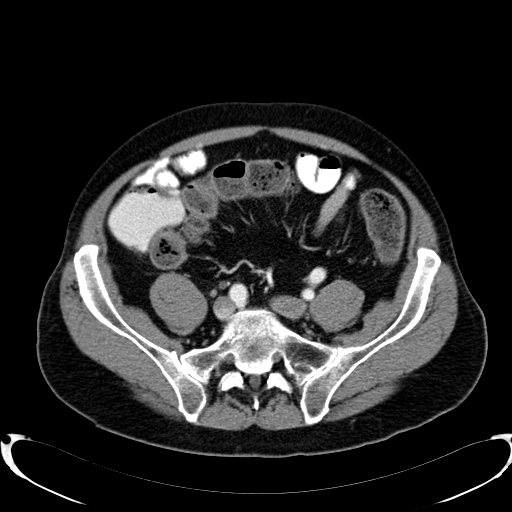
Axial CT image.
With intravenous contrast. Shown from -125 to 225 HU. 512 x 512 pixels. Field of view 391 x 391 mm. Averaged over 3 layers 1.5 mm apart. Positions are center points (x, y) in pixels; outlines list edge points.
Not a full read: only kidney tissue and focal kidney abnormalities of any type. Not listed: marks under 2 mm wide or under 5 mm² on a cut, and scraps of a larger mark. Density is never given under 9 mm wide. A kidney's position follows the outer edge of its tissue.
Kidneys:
No kidney is on this slice, which lies about 6 cm below the level of the kidney.